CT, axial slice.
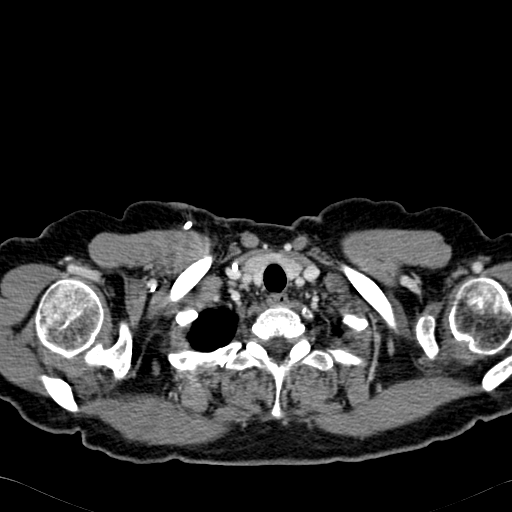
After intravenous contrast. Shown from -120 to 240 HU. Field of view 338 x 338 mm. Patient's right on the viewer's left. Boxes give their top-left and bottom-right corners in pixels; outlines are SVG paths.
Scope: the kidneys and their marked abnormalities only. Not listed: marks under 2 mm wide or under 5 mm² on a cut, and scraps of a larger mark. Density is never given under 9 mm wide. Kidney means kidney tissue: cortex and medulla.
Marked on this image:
This slice is about 22 cm above the level of the kidneys and shows no kidney.